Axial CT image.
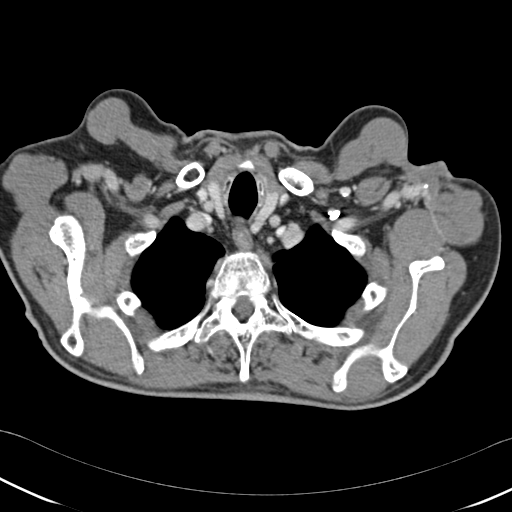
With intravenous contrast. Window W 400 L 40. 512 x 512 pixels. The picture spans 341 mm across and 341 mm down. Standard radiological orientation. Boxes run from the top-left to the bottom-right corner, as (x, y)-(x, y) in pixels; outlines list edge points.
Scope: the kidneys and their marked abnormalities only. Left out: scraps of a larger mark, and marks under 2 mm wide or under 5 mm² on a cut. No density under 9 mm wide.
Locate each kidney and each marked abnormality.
The slice lies above the level of the kidneys, by about 24 cm; no kidney tissue is cut.